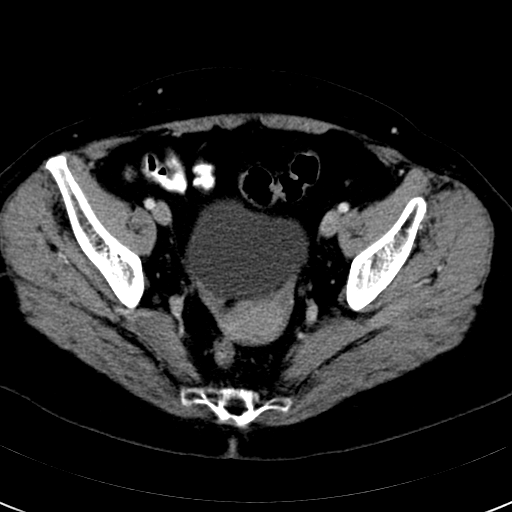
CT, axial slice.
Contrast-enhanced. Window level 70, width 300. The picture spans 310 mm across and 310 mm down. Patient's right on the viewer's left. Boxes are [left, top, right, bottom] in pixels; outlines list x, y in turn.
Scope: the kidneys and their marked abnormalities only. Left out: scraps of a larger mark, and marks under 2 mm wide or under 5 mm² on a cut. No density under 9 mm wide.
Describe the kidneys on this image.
This slice is about 15 cm below the level of the kidneys and shows no kidney.